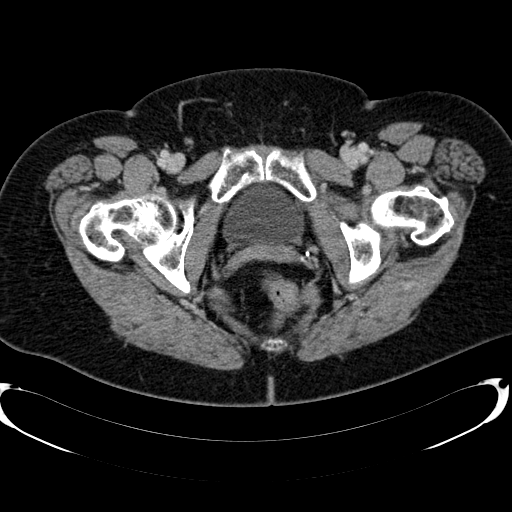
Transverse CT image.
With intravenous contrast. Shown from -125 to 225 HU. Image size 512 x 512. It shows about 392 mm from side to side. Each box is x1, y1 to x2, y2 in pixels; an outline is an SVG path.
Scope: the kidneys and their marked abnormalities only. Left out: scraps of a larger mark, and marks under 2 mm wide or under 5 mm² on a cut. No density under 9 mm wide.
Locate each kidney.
No kidney is on this slice, which lies roughly 17 cm below the level of the kidneys.
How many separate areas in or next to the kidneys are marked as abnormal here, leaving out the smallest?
None.